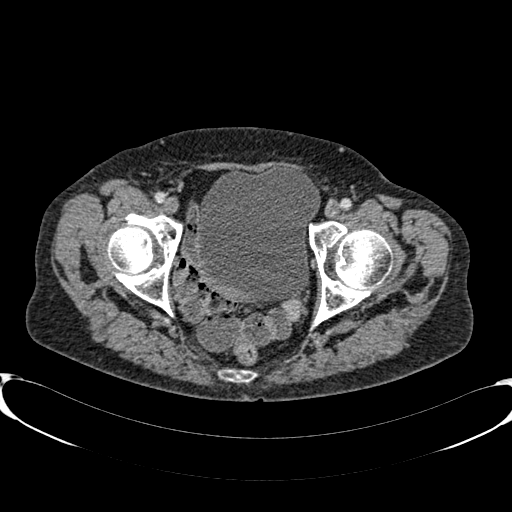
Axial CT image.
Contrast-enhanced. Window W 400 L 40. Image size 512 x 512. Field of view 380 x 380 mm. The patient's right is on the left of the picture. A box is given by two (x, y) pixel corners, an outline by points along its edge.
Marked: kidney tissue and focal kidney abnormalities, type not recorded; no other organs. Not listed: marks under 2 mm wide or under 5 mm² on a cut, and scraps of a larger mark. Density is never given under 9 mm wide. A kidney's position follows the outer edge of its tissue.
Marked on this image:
The slice lies below the level of the kidney, by about 12 cm; no kidney tissue is cut.